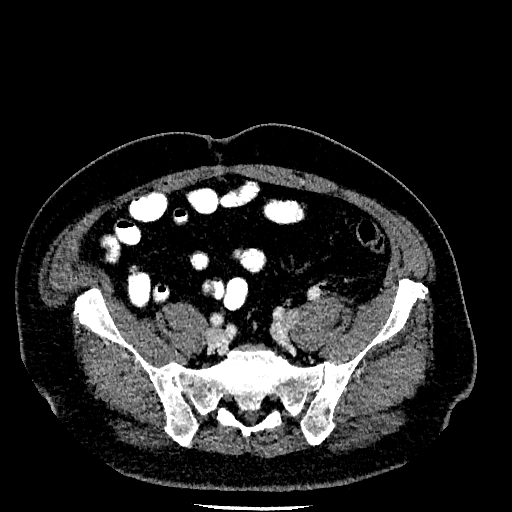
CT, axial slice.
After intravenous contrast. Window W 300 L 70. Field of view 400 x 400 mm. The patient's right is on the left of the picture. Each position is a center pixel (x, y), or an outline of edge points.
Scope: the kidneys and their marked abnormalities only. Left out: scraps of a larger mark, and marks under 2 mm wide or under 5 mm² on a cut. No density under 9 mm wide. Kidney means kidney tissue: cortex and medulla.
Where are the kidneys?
This slice is roughly 6 cm below the level of the kidney and shows no kidney.
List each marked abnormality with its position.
None.